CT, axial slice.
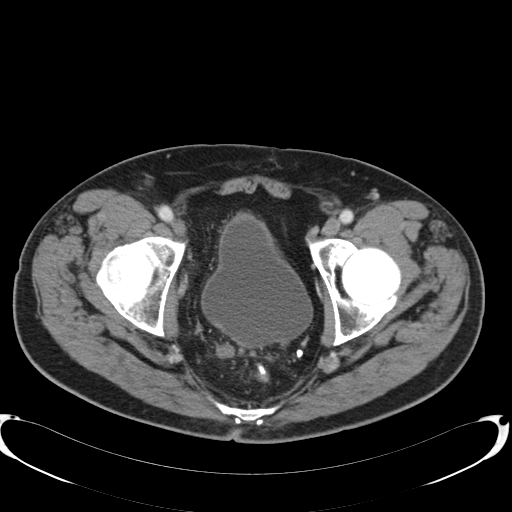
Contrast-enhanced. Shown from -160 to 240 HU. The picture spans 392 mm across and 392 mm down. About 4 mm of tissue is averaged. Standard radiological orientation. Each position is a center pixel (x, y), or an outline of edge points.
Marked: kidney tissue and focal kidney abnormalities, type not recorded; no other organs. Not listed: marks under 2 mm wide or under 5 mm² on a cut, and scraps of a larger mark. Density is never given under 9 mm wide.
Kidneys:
No kidney is on this slice, which lies roughly 13 cm below the level of the kidneys.